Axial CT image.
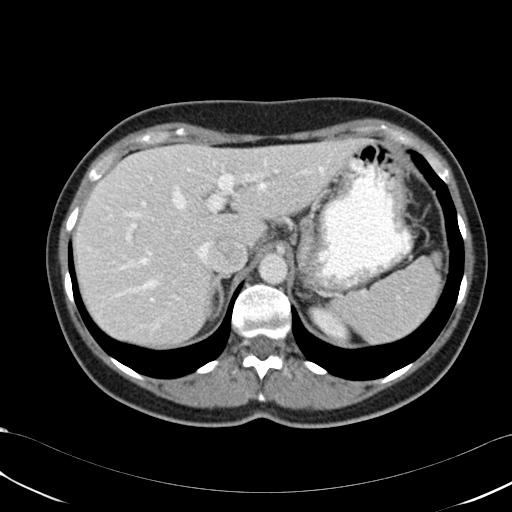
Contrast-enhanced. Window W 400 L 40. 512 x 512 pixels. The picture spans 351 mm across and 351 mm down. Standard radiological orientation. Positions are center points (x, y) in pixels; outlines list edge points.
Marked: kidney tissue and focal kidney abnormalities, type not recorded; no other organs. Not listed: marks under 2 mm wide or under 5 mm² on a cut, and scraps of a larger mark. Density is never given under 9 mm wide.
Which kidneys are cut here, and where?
This cut lies at the very end of the right kidney. Left kidney tissue: outline (311, 307) (318, 307) (335, 314) (348, 328) (348, 330) (350, 332) (350, 340) (347, 343) (335, 343) (332, 341) (325, 333) (312, 323) (309, 316) (309, 309), cut through its upper pole.
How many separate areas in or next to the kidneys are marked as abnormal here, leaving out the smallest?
None.
No abnormality is recorded in the left kidney on this cut.